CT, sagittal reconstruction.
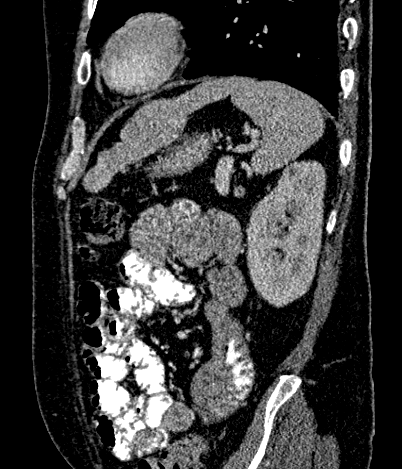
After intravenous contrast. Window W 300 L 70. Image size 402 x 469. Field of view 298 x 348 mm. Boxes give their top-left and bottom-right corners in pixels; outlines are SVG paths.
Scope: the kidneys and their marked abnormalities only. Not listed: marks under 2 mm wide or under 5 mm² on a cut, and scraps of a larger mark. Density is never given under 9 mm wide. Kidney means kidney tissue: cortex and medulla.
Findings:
The left renal parenchyma is at x1=245 y1=158 x2=328 y2=309.
Left renal abnormality, at x1=288 y1=167 x2=296 y2=177; only its edge is cut here.